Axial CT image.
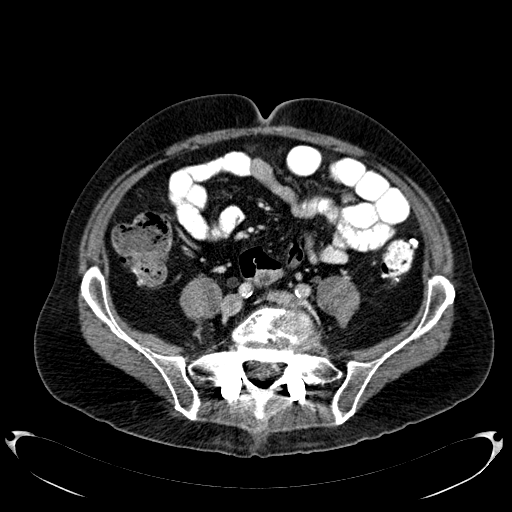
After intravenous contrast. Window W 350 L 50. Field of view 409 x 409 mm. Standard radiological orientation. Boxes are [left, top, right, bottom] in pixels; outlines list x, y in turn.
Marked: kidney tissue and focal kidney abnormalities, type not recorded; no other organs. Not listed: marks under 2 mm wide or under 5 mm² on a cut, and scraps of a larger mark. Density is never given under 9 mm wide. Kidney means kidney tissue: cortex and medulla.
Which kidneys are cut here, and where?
The slice lies below the level of the kidneys, by about 6 cm; no kidney tissue is cut.
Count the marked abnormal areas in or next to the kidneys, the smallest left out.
None.